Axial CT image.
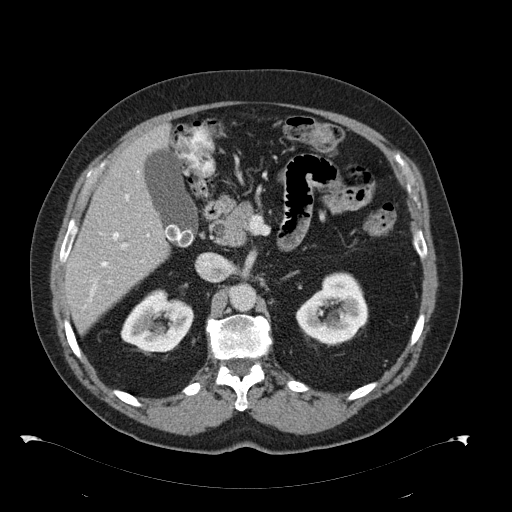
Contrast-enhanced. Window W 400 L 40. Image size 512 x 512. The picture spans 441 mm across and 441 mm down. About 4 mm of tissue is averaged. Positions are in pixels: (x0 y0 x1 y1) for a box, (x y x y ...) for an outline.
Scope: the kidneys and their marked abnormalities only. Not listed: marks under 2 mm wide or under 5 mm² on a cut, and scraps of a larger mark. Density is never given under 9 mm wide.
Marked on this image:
Right kidney tissue: (120 288 196 354). Left kidney (295 271 370 346).
No focal lesion is recorded in either kidney on this cut.